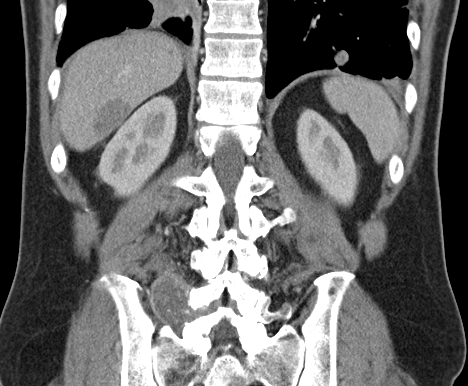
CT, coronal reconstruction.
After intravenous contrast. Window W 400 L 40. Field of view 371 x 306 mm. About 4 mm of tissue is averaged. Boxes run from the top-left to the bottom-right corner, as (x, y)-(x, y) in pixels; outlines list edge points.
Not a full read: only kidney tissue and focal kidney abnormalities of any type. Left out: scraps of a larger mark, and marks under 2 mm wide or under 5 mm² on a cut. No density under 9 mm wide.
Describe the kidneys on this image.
Right kidney (97, 94)-(179, 199). The left renal parenchyma is at (296, 107)-(360, 208).
The right kidney has an abnormality of 5 by 5 mm, lateral part, at (93, 168)-(101, 176).
No abnormality is recorded in the left kidney on this cut.